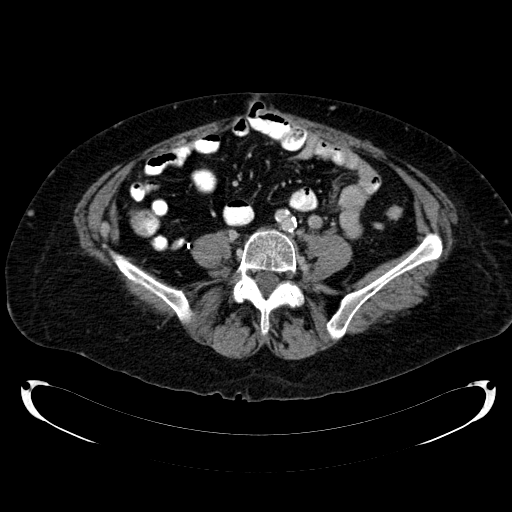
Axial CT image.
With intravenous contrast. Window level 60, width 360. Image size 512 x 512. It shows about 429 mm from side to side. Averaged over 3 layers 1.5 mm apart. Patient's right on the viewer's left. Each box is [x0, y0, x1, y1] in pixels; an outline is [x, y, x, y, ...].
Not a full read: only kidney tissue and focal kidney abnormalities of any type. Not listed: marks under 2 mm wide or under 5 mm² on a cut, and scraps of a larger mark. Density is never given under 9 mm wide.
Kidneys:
The slice lies below the level of the kidney, by about 4 cm; no kidney tissue is cut.